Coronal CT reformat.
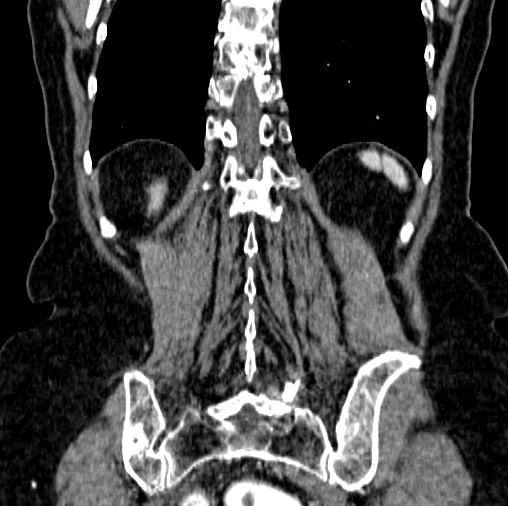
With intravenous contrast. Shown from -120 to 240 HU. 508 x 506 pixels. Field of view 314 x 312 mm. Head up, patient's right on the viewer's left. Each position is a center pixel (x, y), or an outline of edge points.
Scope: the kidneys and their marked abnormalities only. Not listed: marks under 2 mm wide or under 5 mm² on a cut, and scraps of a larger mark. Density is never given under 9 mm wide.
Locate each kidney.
Right kidney tissue: outline (154, 182) (162, 182) (165, 185) (165, 194) (163, 196) (163, 201) (161, 203) (161, 206) (159, 210) (158, 211) (148, 211) (147, 209) (148, 188). The left kidney is not seen on this cut.
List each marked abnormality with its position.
None to list on this cut.